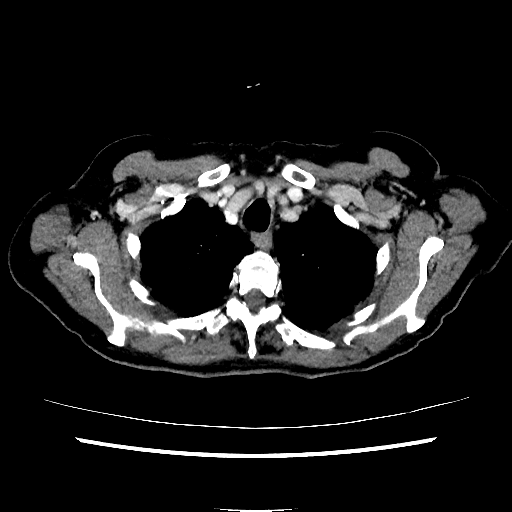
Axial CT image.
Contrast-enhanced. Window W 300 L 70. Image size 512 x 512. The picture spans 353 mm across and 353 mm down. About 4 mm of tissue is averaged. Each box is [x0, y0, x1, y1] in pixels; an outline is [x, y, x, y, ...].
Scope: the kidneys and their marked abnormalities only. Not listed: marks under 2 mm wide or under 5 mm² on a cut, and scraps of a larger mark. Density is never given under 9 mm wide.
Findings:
No kidney is on this slice, which lies roughly 22 cm above the level of the kidneys.